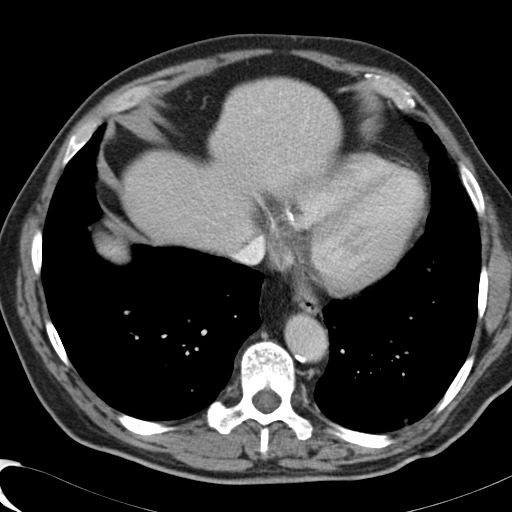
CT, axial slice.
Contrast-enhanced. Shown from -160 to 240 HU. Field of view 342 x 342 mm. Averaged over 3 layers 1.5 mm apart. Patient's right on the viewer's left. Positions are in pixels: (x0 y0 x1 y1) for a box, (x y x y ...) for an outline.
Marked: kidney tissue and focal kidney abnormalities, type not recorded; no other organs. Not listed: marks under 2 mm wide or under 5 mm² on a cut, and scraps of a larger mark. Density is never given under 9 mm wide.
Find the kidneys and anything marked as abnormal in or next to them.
No kidney is on this slice, which lies roughly 7 cm above the level of the kidneys.